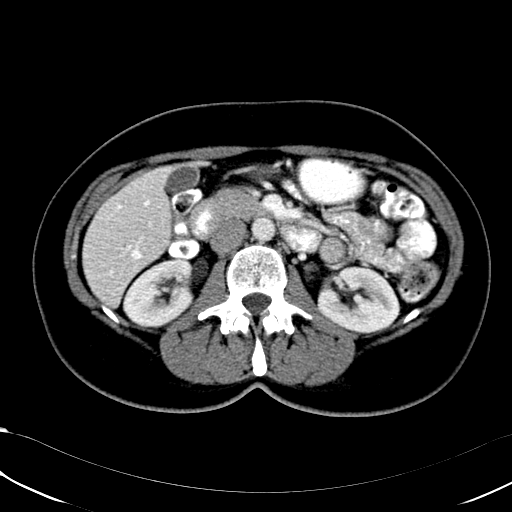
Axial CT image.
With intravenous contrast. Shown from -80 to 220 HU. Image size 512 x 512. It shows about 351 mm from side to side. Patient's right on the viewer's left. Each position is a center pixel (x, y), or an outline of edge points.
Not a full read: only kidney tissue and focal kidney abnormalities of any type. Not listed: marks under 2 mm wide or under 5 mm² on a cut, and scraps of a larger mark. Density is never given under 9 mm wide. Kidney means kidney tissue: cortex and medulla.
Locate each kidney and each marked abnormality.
Right kidney tissue: outline (172, 260) (187, 261) (190, 264) (190, 305) (178, 317) (172, 319) (169, 322) (166, 322) (163, 325) (160, 325) (159, 327) (144, 327) (143, 325) (139, 325) (131, 321) (127, 313) (124, 311) (124, 302) (125, 298) (127, 297) (128, 290) (131, 288) (131, 286) (139, 278) (141, 274) (145, 273) (147, 270) (154, 267) (155, 265) (164, 263) (165, 261). Left kidney tissue: outline (350, 267) (371, 268) (372, 270) (381, 274) (394, 290) (395, 295) (398, 299) (398, 303) (400, 305) (400, 311) (398, 312) (398, 317) (385, 330) (377, 331) (376, 333) (357, 333) (356, 331) (349, 330) (348, 328) (337, 324) (319, 309) (318, 298) (319, 292) (321, 291) (322, 287) (326, 289) (333, 290) (340, 299) (340, 301) (345, 305) (352, 306) (356, 303) (362, 302) (364, 299) (368, 297) (368, 296) (361, 289) (353, 292) (343, 281) (339, 280) (334, 274) (339, 273) (344, 268).
No abnormality is recorded in either kidney on this cut.